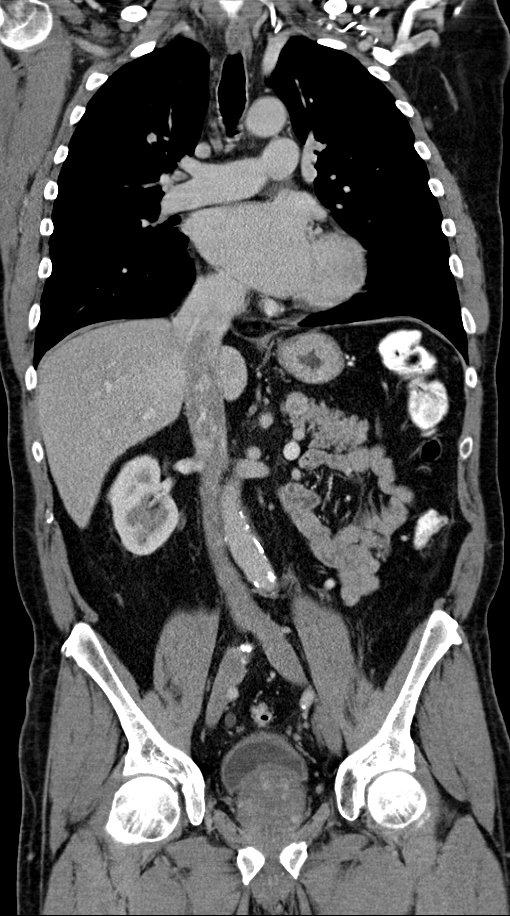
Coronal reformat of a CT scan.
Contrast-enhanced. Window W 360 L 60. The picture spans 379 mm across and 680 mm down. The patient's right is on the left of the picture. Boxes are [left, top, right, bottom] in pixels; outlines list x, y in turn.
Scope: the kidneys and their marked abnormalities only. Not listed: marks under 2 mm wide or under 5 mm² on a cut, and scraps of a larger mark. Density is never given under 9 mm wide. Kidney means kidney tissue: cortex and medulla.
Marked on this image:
Right kidney tissue: [106, 454, 181, 557]. The left kidney is not seen on this cut.
No focal abnormality is marked in the right kidney on this image.